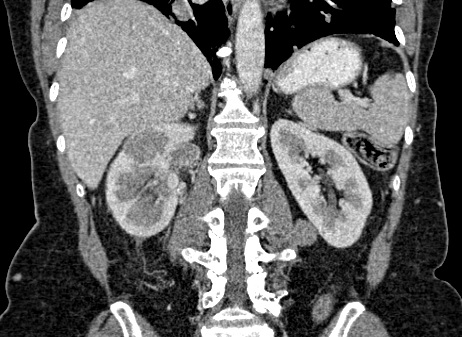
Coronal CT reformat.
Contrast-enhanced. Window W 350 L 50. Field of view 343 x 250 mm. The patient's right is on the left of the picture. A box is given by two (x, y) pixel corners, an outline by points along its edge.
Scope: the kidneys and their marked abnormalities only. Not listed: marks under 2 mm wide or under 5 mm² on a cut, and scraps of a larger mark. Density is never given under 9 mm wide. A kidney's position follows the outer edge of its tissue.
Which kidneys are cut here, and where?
Right kidney tissue: outline (151, 124) (189, 126) (192, 131) (192, 140) (189, 142) (194, 147) (194, 156) (193, 159) (187, 159) (184, 162) (181, 181) (182, 191) (176, 206) (176, 211) (169, 224) (156, 236) (150, 237) (145, 240) (136, 240) (125, 230) (123, 230) (112, 214) (107, 200) (107, 180) (109, 172) (115, 165) (114, 160) (120, 153) (126, 142) (126, 152) (131, 158) (139, 163) (148, 161) (160, 154) (164, 150) (167, 142) (163, 135) (159, 132) (146, 131) (128, 141) (137, 130). Left kidney (268, 118)-(374, 251).
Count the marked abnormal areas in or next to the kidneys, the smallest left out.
One.
- Abnormality of the right kidney, lateral part, 31 x 22 mm, at (125, 130)-(168, 164); average density 65 HU, hypodense to the adjacent parenchyma (120 HU).
The left kidney shows no marked abnormality here.